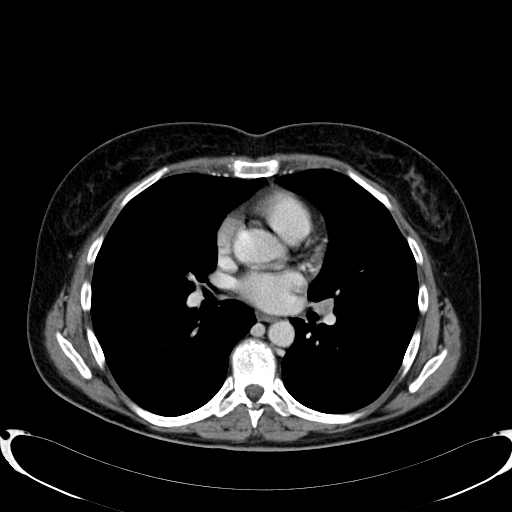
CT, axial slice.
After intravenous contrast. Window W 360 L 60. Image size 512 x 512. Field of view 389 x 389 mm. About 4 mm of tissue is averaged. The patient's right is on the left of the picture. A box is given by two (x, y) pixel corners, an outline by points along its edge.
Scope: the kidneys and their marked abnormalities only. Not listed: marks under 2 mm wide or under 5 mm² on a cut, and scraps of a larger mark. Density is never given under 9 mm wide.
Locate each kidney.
The slice lies above the level of the kidneys, by roughly 12 cm; no kidney tissue is cut.
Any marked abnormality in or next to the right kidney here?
No.
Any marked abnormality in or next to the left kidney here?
No.